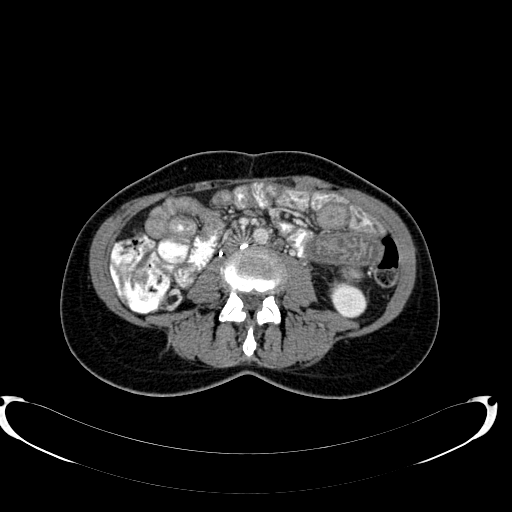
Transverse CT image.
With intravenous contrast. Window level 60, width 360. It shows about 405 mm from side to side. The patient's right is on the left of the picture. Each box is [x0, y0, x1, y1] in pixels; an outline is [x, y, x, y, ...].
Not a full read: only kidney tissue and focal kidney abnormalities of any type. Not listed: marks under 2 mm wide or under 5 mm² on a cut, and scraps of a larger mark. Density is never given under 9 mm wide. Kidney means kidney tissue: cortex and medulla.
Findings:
The right kidney is not seen on this cut. The left renal parenchyma is at [331, 284, 367, 319]; the slice crosses its lower pole.
The left kidney shows no marked lesion here.